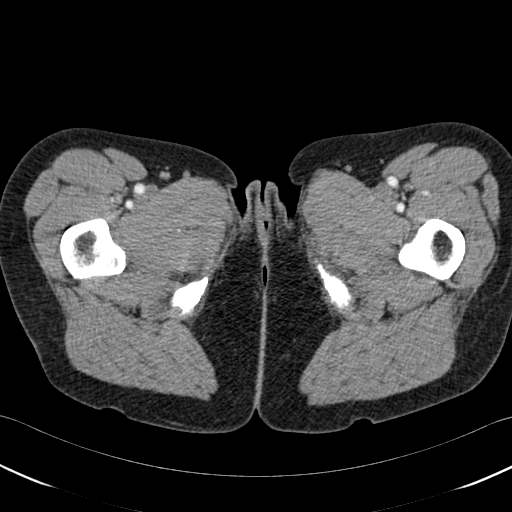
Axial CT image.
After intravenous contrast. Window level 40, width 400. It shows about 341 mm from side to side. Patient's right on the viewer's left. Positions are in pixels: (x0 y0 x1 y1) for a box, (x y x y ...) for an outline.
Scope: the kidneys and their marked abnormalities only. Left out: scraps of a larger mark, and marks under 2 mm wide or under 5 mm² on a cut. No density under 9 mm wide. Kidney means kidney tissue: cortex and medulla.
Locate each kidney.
The slice lies below the level of the kidneys, by roughly 25 cm; no kidney tissue is cut.
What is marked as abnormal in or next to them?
None.